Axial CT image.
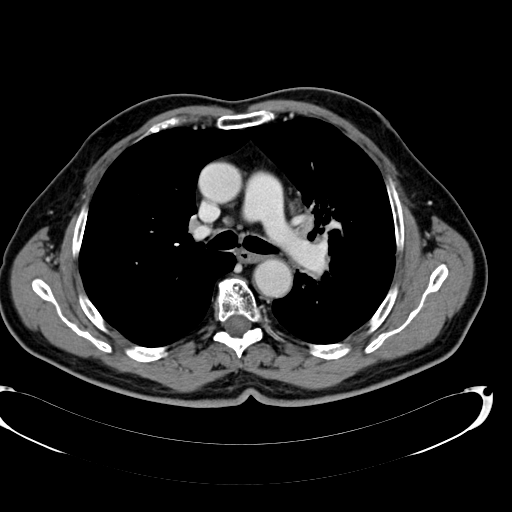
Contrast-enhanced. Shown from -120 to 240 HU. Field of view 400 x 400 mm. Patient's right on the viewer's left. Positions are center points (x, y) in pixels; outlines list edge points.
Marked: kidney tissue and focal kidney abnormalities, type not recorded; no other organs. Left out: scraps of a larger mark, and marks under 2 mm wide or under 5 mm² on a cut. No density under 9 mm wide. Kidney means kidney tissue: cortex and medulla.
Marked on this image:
The slice lies above the level of the kidney, by about 18 cm; no kidney tissue is cut.